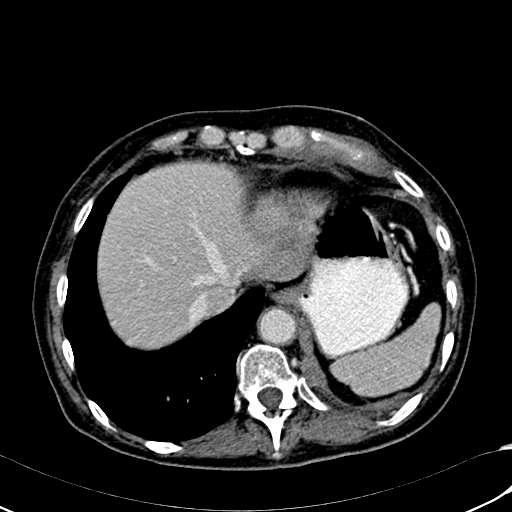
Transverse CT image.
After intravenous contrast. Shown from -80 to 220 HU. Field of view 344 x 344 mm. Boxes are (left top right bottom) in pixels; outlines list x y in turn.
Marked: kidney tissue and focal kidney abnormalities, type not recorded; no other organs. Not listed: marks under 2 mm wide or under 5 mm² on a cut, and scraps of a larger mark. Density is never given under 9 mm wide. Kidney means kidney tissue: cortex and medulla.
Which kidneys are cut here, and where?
The slice lies above the level of the kidneys, by about 4 cm; no kidney tissue is cut.
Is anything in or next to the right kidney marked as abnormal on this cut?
No.
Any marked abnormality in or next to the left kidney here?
No.